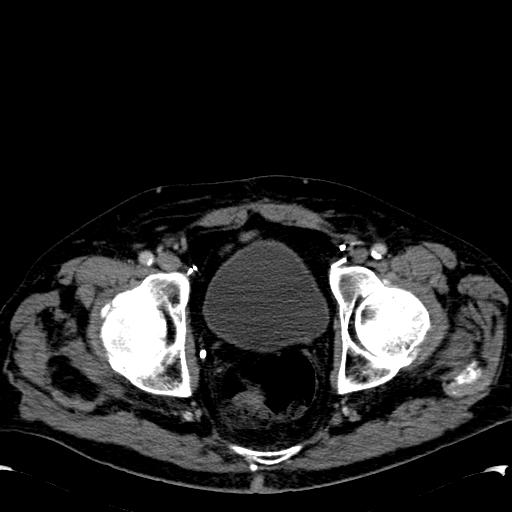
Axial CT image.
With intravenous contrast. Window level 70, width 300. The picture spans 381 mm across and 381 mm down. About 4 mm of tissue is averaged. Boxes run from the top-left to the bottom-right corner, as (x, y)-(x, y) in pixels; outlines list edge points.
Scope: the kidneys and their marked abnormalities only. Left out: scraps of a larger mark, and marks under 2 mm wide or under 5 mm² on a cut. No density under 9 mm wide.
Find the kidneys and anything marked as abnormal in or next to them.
The slice lies below the level of the kidneys, by roughly 17 cm; no kidney tissue is cut.